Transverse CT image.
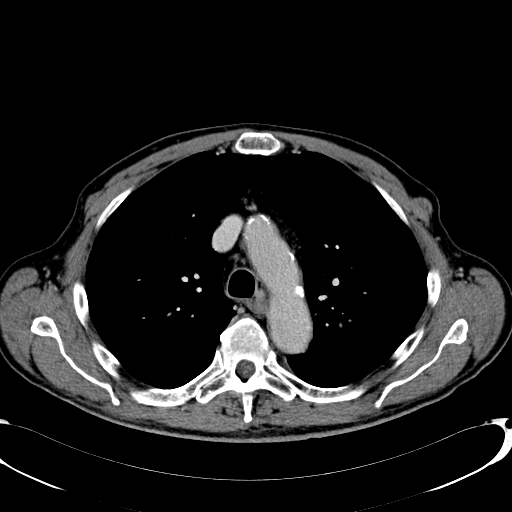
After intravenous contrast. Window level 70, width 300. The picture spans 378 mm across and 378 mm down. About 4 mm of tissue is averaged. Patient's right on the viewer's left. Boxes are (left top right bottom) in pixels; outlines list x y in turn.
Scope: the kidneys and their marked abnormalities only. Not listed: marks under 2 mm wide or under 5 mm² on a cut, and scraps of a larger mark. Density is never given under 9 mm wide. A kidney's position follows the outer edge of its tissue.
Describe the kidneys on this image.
This slice is about 22 cm above the level of the kidneys and shows no kidney.